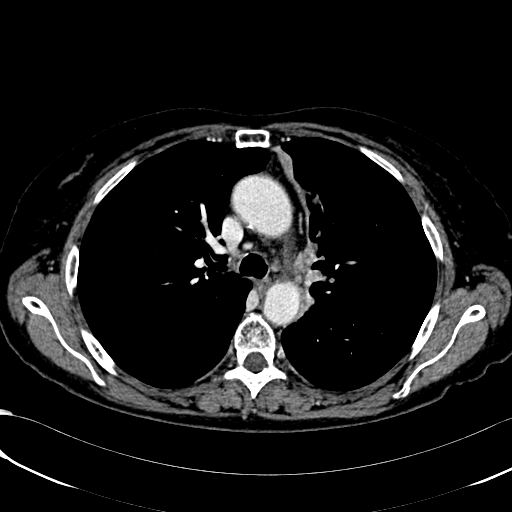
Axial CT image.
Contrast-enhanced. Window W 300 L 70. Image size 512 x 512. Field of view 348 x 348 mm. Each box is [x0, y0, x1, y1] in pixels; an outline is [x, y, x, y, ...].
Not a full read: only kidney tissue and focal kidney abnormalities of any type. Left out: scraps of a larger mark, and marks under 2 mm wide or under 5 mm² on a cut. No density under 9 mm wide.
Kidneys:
No kidney is on this slice, which lies about 18 cm above the level of the kidneys.